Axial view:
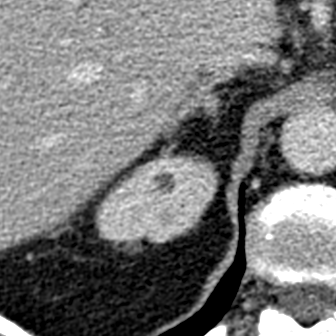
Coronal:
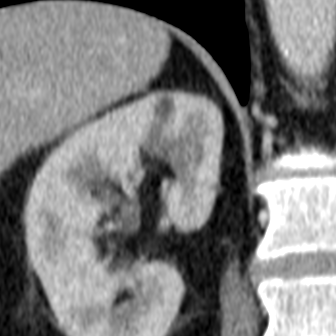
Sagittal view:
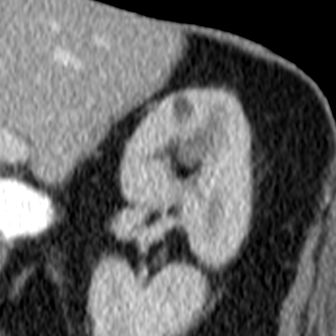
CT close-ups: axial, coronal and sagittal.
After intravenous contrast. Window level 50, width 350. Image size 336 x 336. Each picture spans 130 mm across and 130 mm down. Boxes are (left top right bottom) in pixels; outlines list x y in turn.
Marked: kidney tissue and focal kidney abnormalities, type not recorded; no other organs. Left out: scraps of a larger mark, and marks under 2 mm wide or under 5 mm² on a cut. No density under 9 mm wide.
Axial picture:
The right renal parenchyma is at (94 152 220 246); the slice crosses its upper pole.
10 mm abnormality of the right kidney, at (153 170 182 196).
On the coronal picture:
Right kidney tissue: outline (159 89 165 90 168 93 168 96 160 97 157 102 157 112 161 116 171 116 178 107 177 99 171 96 171 92 175 90 181 90 193 96 205 97 211 104 216 106 217 110 221 114 223 123 222 158 215 205 212 208 207 221 200 229 196 229 193 232 186 233 180 232 173 228 164 227 164 193 166 187 169 186 174 180 174 169 168 159 148 153 144 153 141 156 138 164 126 177 110 178 97 185 94 194 103 202 106 208 97 221 92 242 97 256 106 263 112 271 133 271 143 261 163 260 168 264 172 264 184 282 184 298 180 305 178 317 174 321 170 332 166 335 68 335 60 328 54 317 50 300 45 293 44 287 38 279 37 274 29 260 26 238 26 210 30 190 33 187 36 176 45 161 53 151 66 141 68 137 80 129 88 127 93 121 100 120 110 113 116 112).
10 mm abnormality of the right kidney, upper pole, at (154 94 181 118).
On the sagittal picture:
Right kidney tissue: in two parts, outline (106 259 122 260 128 264 134 274 146 284 151 281 167 264 184 263 195 268 202 274 206 281 206 303 200 314 200 317 188 327 184 333 178 335 95 335 93 321 90 317 89 292 97 268) and outline (193 85 215 85 219 88 228 90 236 99 239 106 249 141 249 160 251 164 252 181 251 212 249 215 248 227 236 255 224 264 217 266 204 263 194 254 188 245 186 235 179 225 179 209 176 205 172 205 164 209 139 206 126 199 122 192 122 164 124 152 126 145 131 141 134 133 141 126 142 121 146 119 156 106 160 104 166 97 173 97 171 110 176 115 188 115 191 110 191 106 188 103 188 99 186 97 180 96 180 92 184 89 190 88).
9 mm abnormality of the right kidney, upper pole, at (169 94 194 118).
Axial (153 170 182 196), coronal (154 94 181 118) and sagittal (169 94 194 118) show the same abnormality: right kidney, upper pole, 10 mm wide, 8 mm deep and 8 mm tall on these cuts.